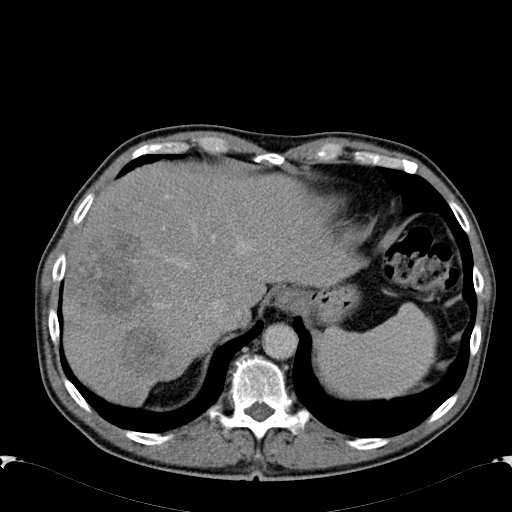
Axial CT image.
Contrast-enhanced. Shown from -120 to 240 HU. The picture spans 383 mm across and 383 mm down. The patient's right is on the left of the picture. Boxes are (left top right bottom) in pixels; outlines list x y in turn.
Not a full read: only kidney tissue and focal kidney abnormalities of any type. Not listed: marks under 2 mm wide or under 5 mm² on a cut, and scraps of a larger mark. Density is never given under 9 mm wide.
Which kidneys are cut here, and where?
No kidney is on this slice, which lies less than 3 cm above the level of the kidneys.
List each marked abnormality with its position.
None.